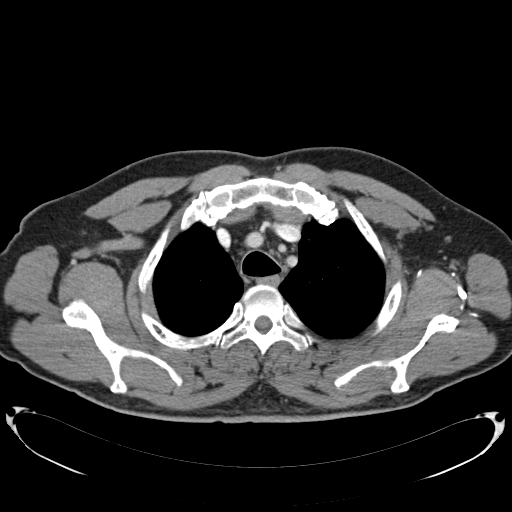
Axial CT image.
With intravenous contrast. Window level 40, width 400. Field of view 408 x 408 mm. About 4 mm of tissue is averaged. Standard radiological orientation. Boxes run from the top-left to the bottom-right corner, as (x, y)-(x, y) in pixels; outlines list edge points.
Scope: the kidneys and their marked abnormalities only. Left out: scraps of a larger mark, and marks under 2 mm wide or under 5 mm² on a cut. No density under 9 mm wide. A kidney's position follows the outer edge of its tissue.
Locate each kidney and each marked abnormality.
No kidney is on this slice, which lies roughly 27 cm above the level of the kidneys.